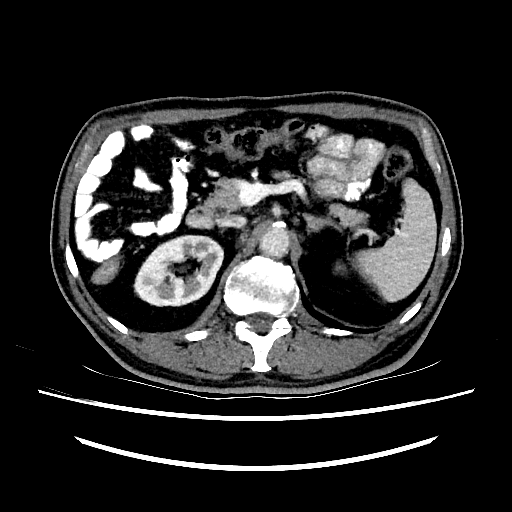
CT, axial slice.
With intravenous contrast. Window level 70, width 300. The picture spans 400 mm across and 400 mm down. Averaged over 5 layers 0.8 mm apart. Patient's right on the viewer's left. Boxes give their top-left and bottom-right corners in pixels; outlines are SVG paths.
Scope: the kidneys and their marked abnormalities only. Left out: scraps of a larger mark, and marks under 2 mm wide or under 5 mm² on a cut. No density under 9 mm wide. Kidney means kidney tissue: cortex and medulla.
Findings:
The right renal parenchyma is at x1=132 y1=233 x2=226 y2=309. This cut lies at the very end of the left kidney.
No focal abnormality is marked in the right kidney on this image.